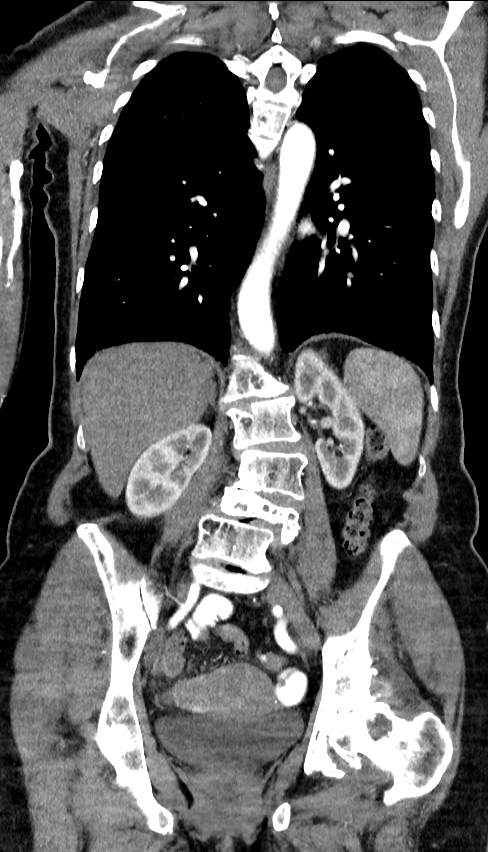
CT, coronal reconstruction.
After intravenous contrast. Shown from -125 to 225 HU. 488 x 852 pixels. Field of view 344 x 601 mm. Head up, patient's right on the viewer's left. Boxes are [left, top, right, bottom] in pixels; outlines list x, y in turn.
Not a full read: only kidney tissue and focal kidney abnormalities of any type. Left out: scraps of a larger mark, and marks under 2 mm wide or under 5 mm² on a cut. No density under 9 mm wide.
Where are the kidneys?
The right renal parenchyma is at [124, 423, 214, 518]. Left kidney [293, 348, 366, 490].
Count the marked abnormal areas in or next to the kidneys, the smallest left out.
None.
No focal abnormality is marked in either kidney on this image.